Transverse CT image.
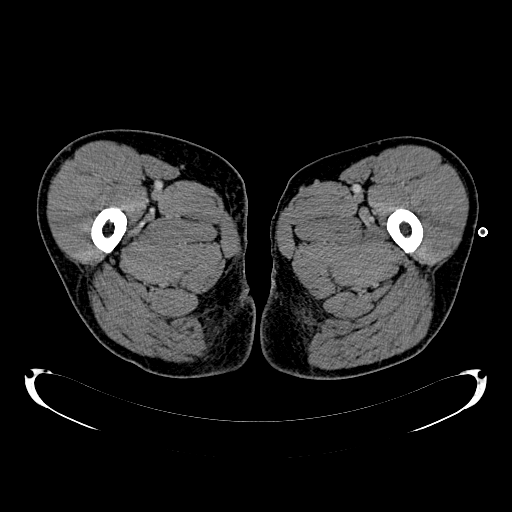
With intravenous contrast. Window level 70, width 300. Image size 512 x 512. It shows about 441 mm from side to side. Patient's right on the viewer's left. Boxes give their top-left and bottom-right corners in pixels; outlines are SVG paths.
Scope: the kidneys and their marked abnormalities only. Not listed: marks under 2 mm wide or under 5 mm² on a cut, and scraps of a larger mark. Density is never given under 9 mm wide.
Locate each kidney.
No kidney is on this slice, which lies roughly 25 cm below the level of the kidneys.
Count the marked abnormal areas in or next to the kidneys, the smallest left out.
None.